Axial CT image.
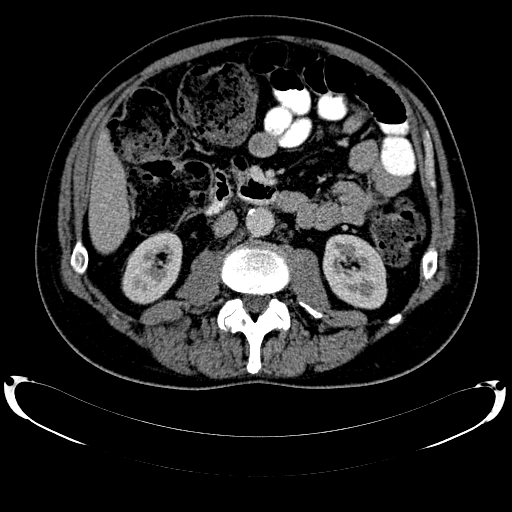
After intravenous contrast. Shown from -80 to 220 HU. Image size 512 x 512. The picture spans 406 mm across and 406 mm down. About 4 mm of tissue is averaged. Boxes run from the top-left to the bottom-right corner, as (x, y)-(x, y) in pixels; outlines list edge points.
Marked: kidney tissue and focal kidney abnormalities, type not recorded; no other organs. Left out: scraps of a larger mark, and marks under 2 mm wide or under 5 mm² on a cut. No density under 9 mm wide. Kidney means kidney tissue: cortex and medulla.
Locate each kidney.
Right kidney tissue: outline (162, 232) (172, 232) (180, 238) (182, 243) (181, 268) (173, 285) (164, 295) (151, 303) (137, 304) (130, 300) (124, 293) (122, 287) (122, 277) (124, 269) (126, 269) (131, 254) (140, 243) (148, 239) (148, 237) (154, 236). Left kidney tissue: outline (342, 234) (363, 238) (366, 241) (368, 241) (380, 255) (381, 260) (384, 264) (384, 268) (386, 269) (387, 295) (384, 302) (378, 308) (364, 308) (348, 304) (336, 295) (326, 281) (322, 269) (325, 244) (329, 238) (334, 235).
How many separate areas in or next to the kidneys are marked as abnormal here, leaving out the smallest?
None.
No lesion is recorded in either kidney on this cut.